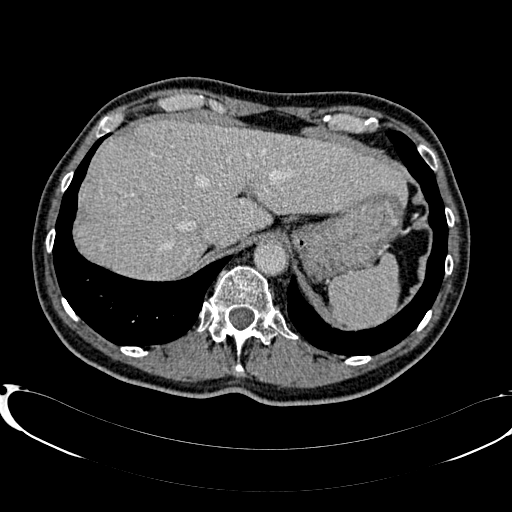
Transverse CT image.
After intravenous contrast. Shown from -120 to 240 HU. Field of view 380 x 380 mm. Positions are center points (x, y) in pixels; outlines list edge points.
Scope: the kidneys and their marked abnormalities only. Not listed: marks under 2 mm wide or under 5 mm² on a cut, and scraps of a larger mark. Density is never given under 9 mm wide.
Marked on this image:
The slice lies above the level of the kidney, by about 6 cm; no kidney tissue is cut.